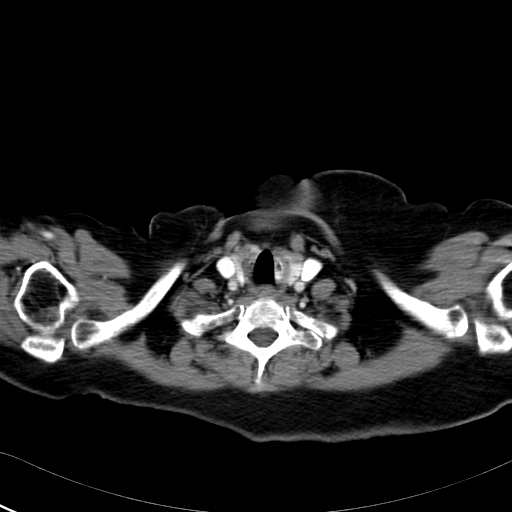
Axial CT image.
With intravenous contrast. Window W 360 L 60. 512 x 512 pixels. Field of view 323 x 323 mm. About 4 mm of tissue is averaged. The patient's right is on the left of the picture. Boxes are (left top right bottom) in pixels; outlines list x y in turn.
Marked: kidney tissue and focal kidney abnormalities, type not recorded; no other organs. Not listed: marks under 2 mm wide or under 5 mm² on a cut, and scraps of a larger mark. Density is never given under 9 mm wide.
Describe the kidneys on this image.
This slice is roughly 27 cm above the level of the kidneys and shows no kidney.